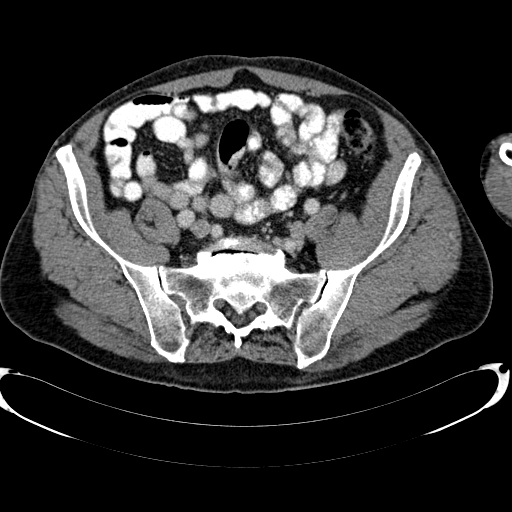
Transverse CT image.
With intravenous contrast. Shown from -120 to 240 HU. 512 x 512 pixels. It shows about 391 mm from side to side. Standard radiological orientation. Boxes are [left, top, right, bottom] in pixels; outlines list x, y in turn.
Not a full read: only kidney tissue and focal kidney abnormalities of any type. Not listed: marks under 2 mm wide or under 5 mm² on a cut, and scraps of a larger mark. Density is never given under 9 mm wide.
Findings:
The slice lies below the level of the kidneys, by about 8 cm; no kidney tissue is cut.